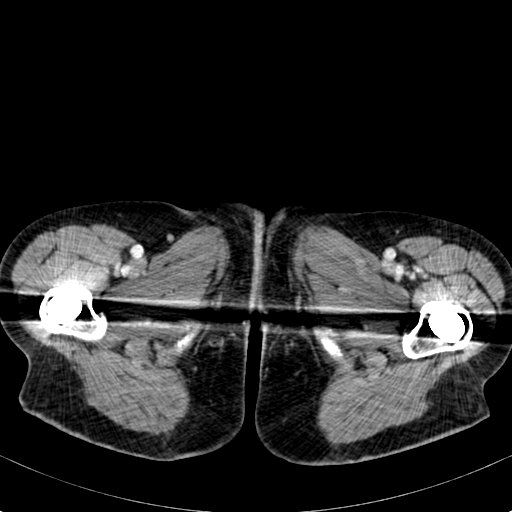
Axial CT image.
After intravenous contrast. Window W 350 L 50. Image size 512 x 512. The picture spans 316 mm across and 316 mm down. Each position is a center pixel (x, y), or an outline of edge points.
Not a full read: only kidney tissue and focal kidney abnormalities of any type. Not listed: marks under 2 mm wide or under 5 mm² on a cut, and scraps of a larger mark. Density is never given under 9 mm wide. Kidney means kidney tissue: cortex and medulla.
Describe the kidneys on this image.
No kidney is on this slice, which lies roughly 24 cm below the level of the kidneys.